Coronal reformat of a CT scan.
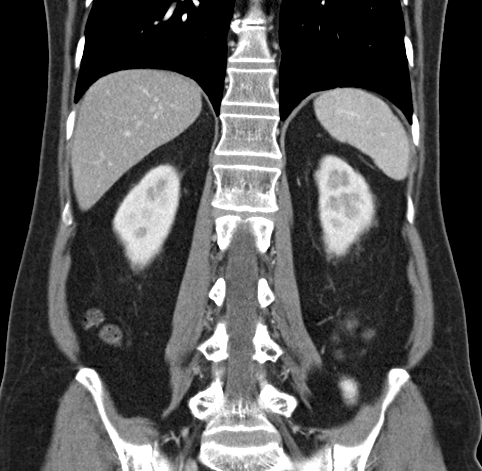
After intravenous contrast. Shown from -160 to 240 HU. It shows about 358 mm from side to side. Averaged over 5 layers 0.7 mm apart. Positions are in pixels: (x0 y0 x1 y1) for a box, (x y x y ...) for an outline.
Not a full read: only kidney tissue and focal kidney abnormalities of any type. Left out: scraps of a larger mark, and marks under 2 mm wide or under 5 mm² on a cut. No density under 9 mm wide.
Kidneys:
Right kidney (112 163 182 267). Left kidney (313 153 377 258).
No focal abnormality is marked in either kidney on this image.